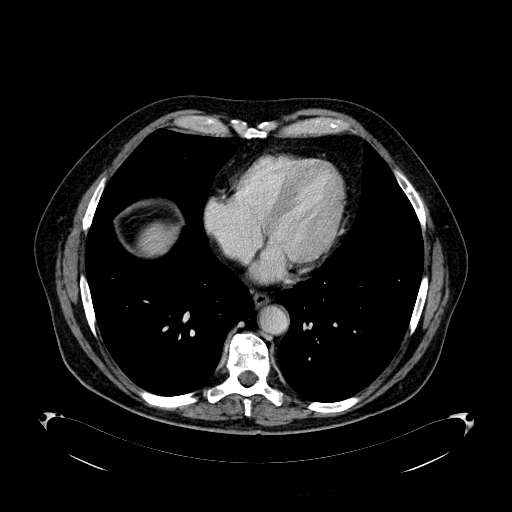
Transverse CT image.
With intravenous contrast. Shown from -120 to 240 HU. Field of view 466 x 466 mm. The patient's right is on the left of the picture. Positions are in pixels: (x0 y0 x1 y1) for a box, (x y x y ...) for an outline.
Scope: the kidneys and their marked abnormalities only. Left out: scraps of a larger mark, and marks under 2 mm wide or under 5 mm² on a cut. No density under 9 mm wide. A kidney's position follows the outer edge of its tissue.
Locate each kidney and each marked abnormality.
The slice lies above the level of the kidneys, by about 12 cm; no kidney tissue is cut.